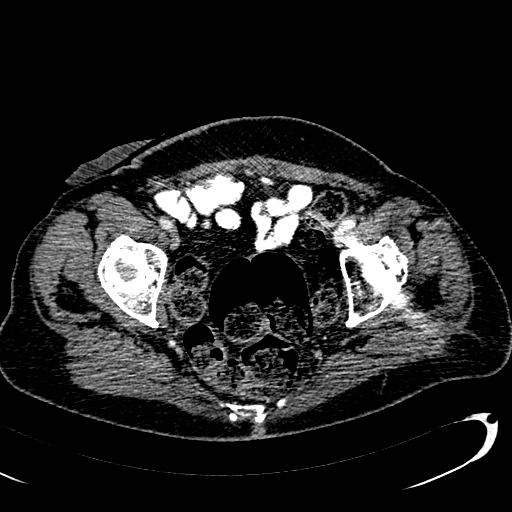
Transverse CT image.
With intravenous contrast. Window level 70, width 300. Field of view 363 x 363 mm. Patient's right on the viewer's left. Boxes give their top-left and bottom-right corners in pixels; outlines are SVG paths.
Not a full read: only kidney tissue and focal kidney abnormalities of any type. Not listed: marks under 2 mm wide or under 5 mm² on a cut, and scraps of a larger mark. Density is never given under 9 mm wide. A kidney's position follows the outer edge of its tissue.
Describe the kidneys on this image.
The slice lies below the level of the kidneys, by roughly 11 cm; no kidney tissue is cut.